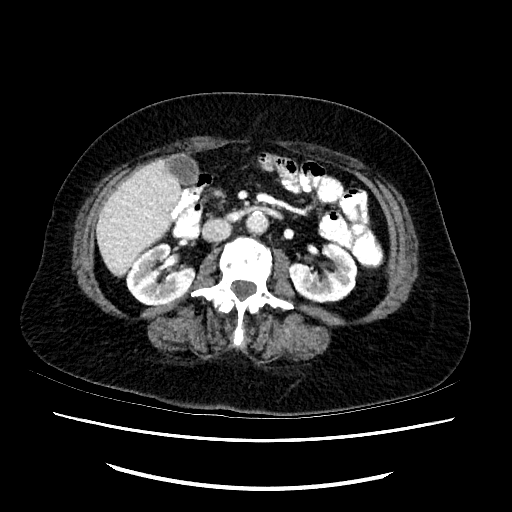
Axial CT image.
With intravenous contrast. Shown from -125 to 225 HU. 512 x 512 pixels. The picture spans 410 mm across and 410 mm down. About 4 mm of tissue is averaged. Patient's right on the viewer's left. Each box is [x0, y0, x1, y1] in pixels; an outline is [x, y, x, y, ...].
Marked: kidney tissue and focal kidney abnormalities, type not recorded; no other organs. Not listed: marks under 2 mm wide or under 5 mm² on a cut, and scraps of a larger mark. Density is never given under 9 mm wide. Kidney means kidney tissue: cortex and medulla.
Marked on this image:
Right kidney tissue: outline [161, 244, 170, 246, 170, 255, 163, 262, 157, 263, 155, 267, 159, 273, 157, 281, 159, 283, 165, 279, 167, 274, 178, 272, 182, 269, 194, 269, 195, 279, 190, 289, 180, 298, 174, 299, 161, 305, 144, 305, 134, 297, 127, 286, 127, 279, 138, 259, 145, 253], cut through its middle third. Left kidney tissue: outline [330, 244, 337, 246, 349, 254, 355, 262, 357, 266, 355, 287, 345, 297, 337, 301, 318, 302, 309, 300, 297, 291, 290, 275, 290, 267, 296, 263, 304, 264, 318, 279, 327, 273, 332, 273, 335, 269, 335, 266, 325, 255, 324, 252, 325, 247]; the slice crosses its middle third.
No focal abnormality is marked in either kidney on this image.